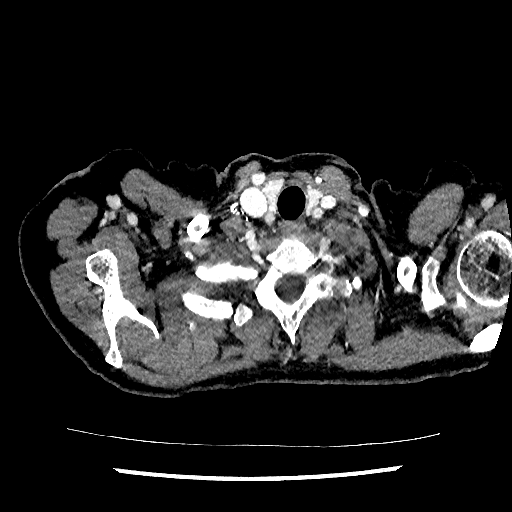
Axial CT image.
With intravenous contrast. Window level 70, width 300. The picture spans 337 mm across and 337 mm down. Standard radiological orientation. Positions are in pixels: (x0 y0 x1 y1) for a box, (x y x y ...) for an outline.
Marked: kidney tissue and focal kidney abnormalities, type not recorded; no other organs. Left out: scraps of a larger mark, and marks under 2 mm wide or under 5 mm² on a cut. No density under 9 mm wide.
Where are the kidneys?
This slice is about 27 cm above the level of the kidneys and shows no kidney.
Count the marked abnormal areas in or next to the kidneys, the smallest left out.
None.